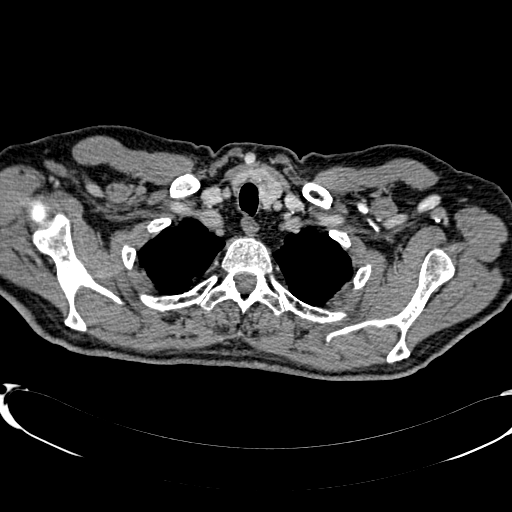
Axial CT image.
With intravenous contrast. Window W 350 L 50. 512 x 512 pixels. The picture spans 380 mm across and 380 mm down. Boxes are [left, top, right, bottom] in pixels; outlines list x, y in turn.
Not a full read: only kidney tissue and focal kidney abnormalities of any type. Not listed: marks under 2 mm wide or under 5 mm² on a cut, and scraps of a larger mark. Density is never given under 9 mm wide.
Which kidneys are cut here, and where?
This slice is roughly 30 cm above the level of the kidney and shows no kidney.
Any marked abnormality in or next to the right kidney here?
No.
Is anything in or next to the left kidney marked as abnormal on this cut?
No.